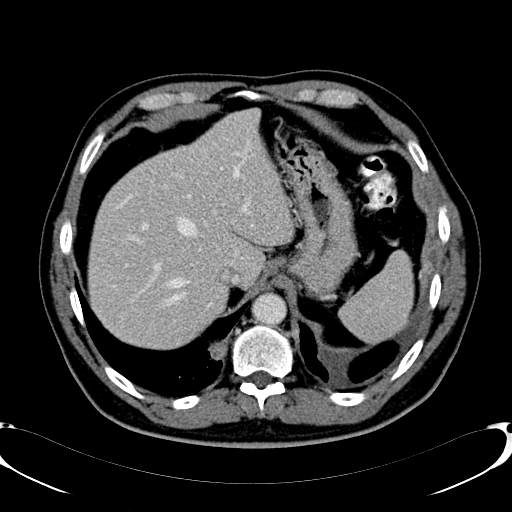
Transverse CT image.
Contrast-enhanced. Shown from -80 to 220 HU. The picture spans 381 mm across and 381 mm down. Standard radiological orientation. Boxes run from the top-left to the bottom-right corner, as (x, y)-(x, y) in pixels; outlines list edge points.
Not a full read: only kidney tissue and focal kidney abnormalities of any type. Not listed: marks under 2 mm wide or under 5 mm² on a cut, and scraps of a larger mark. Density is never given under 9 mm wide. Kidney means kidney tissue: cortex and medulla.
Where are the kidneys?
This slice is about 5 cm above the level of the kidneys and shows no kidney.
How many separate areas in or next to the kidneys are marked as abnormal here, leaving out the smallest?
None.